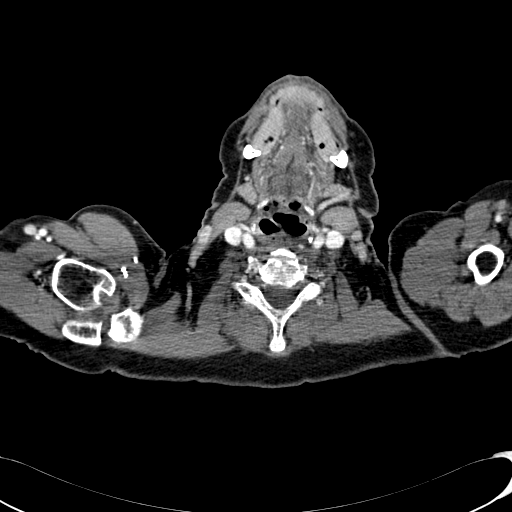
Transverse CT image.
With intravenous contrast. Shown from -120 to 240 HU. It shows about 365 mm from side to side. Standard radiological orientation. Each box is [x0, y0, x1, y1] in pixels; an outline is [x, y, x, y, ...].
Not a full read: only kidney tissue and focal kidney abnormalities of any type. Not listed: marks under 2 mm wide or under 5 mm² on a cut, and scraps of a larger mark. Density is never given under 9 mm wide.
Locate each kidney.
The slice lies above the level of the kidneys, by roughly 27 cm; no kidney tissue is cut.
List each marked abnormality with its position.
None.